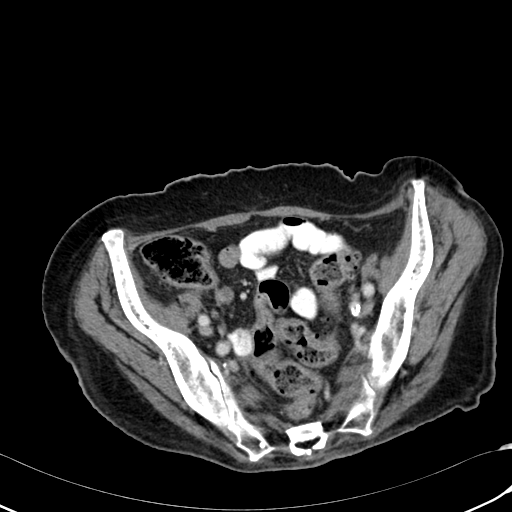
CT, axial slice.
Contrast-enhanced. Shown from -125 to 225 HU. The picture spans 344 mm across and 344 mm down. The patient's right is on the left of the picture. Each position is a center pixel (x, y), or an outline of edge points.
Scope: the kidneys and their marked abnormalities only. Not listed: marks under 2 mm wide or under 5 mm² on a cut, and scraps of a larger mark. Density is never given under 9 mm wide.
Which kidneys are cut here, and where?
The slice lies below the level of the kidneys, by about 9 cm; no kidney tissue is cut.
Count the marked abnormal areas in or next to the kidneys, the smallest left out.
None.